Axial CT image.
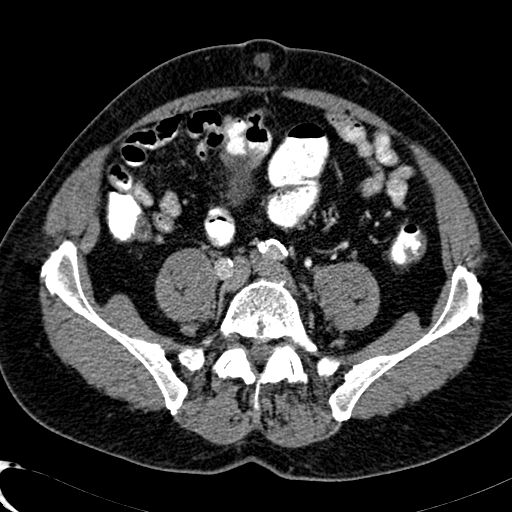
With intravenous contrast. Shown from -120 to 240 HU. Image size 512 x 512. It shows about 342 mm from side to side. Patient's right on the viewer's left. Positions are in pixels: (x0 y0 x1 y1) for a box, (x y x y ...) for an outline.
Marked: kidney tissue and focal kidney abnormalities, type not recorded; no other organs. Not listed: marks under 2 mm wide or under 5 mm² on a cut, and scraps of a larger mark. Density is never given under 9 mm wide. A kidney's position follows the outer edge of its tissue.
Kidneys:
No kidney is on this slice, which lies about 3 cm below the level of the kidneys.